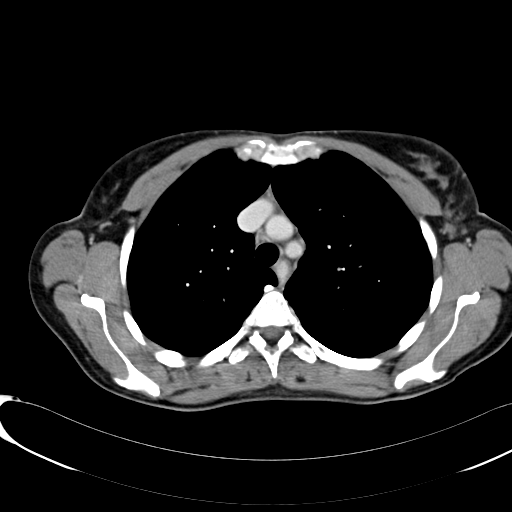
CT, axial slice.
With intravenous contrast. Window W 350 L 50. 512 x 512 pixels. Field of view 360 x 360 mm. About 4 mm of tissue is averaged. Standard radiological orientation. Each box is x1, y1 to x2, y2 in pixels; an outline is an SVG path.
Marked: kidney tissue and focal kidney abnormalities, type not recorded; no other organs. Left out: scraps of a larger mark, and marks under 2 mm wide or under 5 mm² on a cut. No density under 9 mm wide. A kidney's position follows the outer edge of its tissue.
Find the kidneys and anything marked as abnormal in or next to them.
No kidney is on this slice, which lies roughly 18 cm above the level of the kidneys.